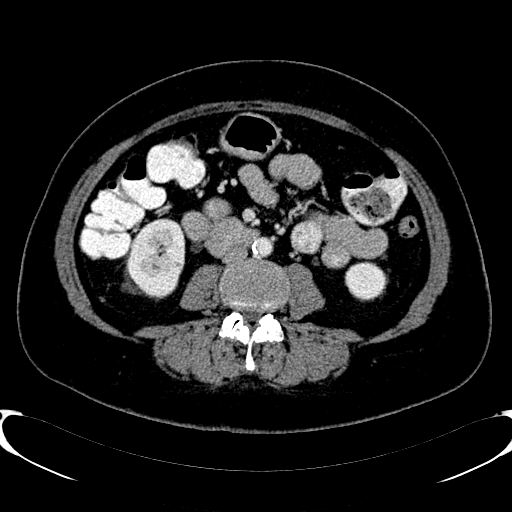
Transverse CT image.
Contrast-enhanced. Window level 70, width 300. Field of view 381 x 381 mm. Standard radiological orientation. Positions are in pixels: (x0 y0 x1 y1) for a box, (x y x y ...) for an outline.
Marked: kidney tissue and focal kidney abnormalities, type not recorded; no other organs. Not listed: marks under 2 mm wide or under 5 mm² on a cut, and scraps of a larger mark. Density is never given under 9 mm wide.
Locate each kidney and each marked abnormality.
Right kidney tissue: outline (159 219 172 220 179 226 181 233 184 237 186 249 185 265 180 278 177 280 176 288 169 296 163 298 153 297 150 294 144 292 134 280 133 276 130 275 128 265 134 239 140 233 142 228 147 226 149 223). Left kidney tissue: outline (361 262 368 262 378 266 380 269 382 269 387 278 386 289 379 297 375 298 374 300 359 300 349 292 347 285 345 284 345 273 347 272 349 267), cut through its lower third.
Lesion of the right kidney, at (175 262 181 267); seen only at its margin on this cut.
No lesion is recorded in the left kidney on this cut.